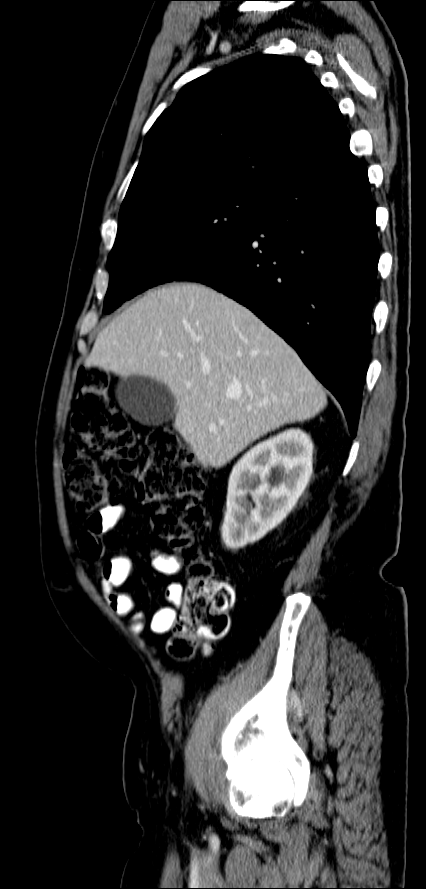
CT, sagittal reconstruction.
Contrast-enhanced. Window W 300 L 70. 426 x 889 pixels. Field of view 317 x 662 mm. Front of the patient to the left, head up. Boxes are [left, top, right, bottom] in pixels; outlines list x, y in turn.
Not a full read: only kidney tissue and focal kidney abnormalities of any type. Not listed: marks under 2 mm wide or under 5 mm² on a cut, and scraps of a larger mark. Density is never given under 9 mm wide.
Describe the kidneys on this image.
Right kidney tissue: outline [285, 430, 301, 430, 307, 434, 312, 442, 312, 476, 307, 486, 307, 490, 297, 503, 296, 507, 277, 528, 268, 532, 261, 540, 254, 544, 250, 544, 240, 550, 229, 550, 223, 544, 222, 523, 225, 516, 227, 491, 231, 471, 234, 465, 251, 448, 258, 443, 265, 441].
The right kidney shows no marked abnormality here.